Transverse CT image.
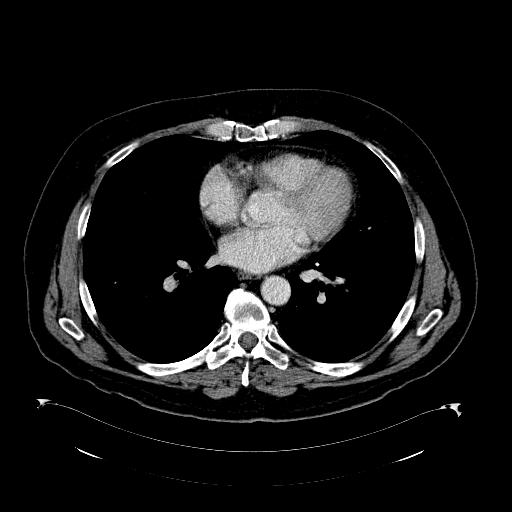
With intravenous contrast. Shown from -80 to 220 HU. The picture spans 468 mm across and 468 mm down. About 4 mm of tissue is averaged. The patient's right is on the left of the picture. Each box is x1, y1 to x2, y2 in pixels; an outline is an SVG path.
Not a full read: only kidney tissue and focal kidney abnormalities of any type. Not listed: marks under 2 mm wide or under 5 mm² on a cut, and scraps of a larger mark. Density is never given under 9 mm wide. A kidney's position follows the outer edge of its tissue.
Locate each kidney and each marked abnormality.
The slice lies above the level of the kidneys, by roughly 11 cm; no kidney tissue is cut.